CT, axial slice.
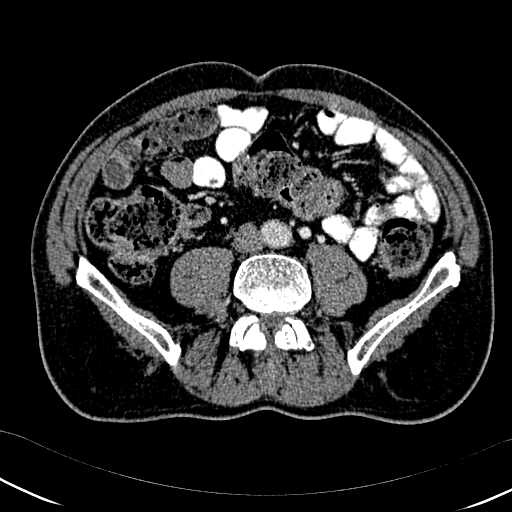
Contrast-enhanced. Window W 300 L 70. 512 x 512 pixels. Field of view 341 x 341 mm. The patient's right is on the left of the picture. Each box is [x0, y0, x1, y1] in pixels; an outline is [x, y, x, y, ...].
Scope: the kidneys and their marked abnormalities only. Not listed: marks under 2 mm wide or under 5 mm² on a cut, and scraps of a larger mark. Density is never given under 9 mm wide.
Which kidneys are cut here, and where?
The slice lies below the level of the kidneys, by roughly 3 cm; no kidney tissue is cut.
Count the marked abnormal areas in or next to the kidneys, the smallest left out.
None.